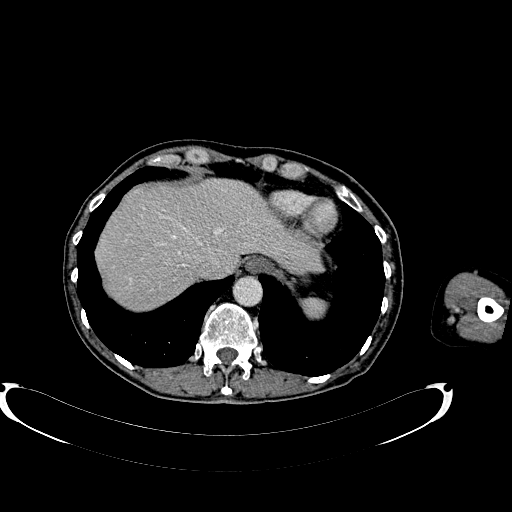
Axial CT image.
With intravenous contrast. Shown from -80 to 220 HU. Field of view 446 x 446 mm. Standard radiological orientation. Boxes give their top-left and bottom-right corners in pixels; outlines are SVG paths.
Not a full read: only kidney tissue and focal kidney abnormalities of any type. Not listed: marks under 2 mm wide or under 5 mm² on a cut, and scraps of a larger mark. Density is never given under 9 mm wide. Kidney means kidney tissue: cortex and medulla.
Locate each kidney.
No kidney is on this slice, which lies roughly 3 cm above the level of the kidneys.
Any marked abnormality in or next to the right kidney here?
No.
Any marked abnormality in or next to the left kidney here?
No.